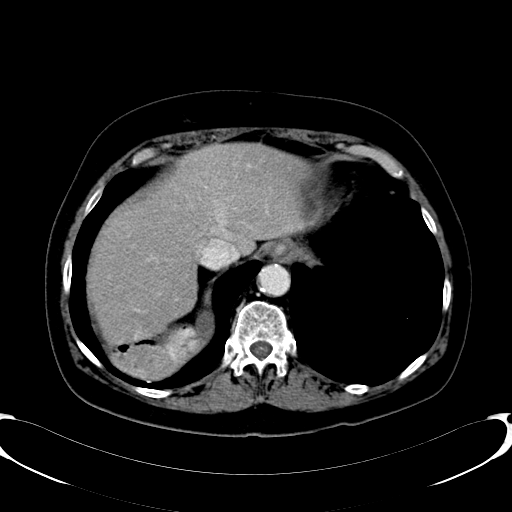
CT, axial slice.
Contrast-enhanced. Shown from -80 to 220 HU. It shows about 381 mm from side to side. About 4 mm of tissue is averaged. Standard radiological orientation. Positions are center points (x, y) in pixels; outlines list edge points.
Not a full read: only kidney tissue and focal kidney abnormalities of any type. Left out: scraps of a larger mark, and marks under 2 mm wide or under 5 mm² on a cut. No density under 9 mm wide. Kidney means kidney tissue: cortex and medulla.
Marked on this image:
This slice is less than 3 cm above the level of the kidney and shows no kidney.